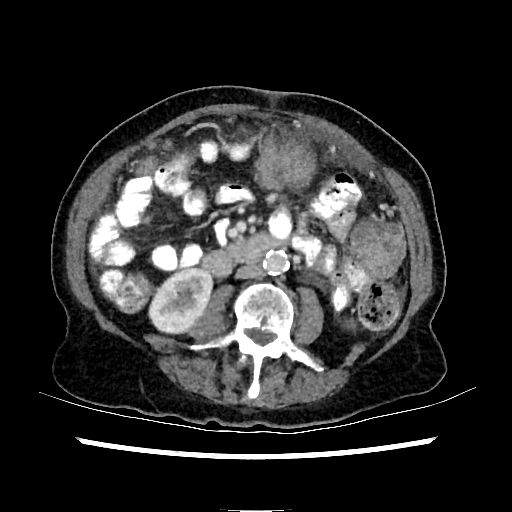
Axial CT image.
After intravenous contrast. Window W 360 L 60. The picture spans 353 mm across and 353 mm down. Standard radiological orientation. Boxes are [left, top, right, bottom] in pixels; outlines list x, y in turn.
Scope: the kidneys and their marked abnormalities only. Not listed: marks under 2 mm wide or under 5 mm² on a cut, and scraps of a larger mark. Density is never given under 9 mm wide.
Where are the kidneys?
Right kidney tissue: outline [188, 269, 205, 270, 212, 280, 212, 290, 210, 291, 206, 306, 199, 316, 185, 331, 162, 331, 157, 328, 150, 319, 152, 300, 158, 290, 174, 275]; the slice crosses its lower pole. The left kidney is not seen on this cut.
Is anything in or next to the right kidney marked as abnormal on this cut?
No. No focal abnormality is recorded in the right kidney on this cut.
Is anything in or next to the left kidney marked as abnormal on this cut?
No.